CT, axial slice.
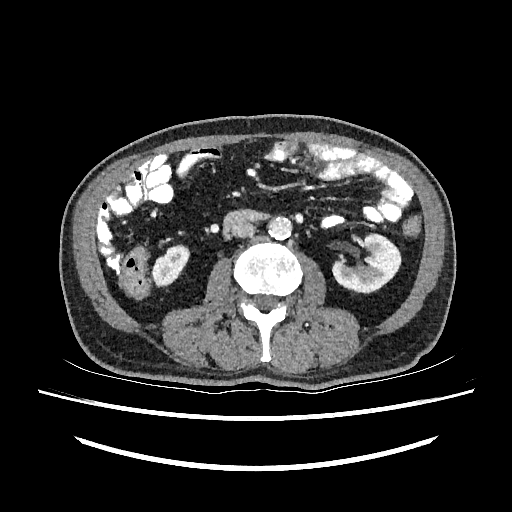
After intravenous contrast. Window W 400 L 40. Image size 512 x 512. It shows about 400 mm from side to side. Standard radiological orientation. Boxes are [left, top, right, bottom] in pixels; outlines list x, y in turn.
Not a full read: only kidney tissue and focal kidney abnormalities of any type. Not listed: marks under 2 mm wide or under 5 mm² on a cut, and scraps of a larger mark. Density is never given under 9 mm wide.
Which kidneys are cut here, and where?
The right renal parenchyma is at [151, 244, 191, 288], cut through its lower third. Left kidney [330, 232, 404, 296], at the level of its middle third.
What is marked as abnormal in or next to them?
No focal lesion is recorded in either kidney on this cut.